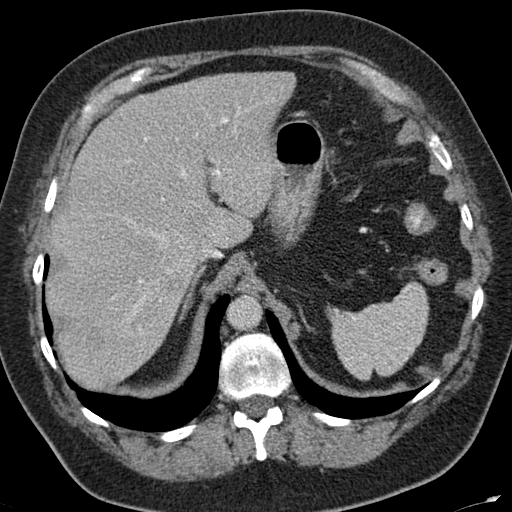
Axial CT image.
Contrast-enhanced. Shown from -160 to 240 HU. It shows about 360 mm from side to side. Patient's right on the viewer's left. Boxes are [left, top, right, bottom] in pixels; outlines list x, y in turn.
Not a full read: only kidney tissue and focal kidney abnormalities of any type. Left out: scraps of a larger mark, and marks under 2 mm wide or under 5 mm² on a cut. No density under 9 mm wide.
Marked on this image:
This slice is less than 3 cm above the level of the kidneys and shows no kidney.